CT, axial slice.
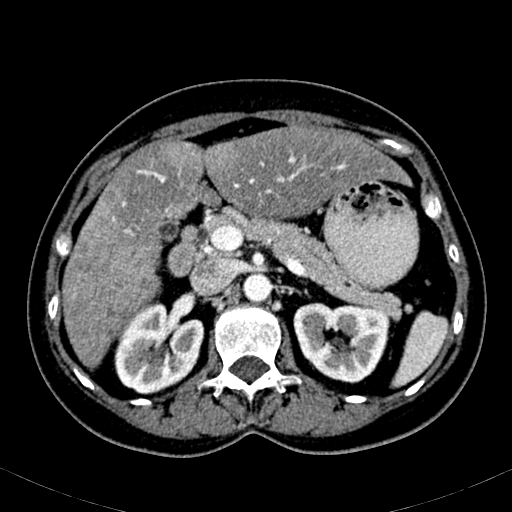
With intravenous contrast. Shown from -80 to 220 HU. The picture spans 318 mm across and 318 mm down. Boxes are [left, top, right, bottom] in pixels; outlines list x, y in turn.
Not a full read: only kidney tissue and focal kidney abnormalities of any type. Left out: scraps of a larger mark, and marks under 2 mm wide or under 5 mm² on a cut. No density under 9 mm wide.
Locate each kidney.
Right kidney tissue: outline [158, 304, 164, 304, 166, 306, 167, 320, 164, 331, 161, 333, 152, 347, 154, 353, 157, 356, 169, 357, 173, 353, 170, 342, 176, 329, 184, 323, 193, 320, 200, 320, 204, 324, 204, 337, 197, 361, 192, 370, 183, 380, 163, 388, 160, 391, 150, 394, 141, 394, 133, 388, 128, 388, 122, 384, 116, 372, 115, 356, 119, 348, 119, 345, 135, 316, 148, 307]. Left kidney tissue: outline [315, 304, 324, 305, 332, 311, 343, 306, 360, 307, 368, 310, 379, 311, 387, 317, 388, 334, 384, 350, 376, 365, 361, 381, 350, 383, 348, 381, 344, 381, 329, 376, 315, 367, 304, 355, 298, 336, 296, 335, 296, 331, 294, 329, 294, 319, 299, 310, 298, 308, 302, 306, 311, 306].
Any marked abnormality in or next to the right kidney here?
No. The right kidney shows no marked focal abnormality here.
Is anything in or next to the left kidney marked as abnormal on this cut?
No. No focal abnormality is marked in the left kidney on this image.